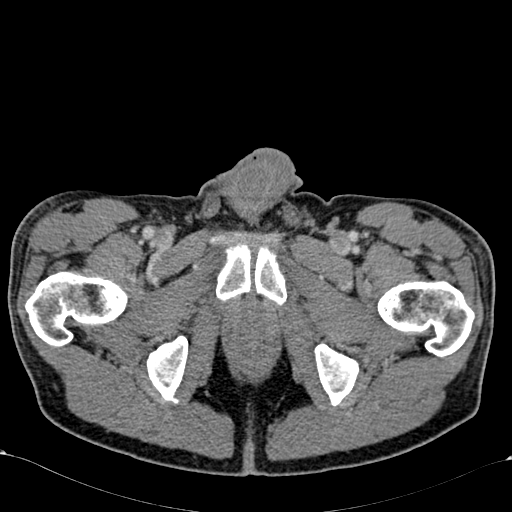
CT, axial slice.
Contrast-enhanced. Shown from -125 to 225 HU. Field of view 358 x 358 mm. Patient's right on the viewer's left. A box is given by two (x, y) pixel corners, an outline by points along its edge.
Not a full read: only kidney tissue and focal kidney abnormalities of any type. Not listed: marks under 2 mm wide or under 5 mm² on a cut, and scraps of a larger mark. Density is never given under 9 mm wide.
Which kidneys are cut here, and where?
This slice is roughly 20 cm below the level of the kidney and shows no kidney.
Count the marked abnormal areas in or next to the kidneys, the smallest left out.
None.